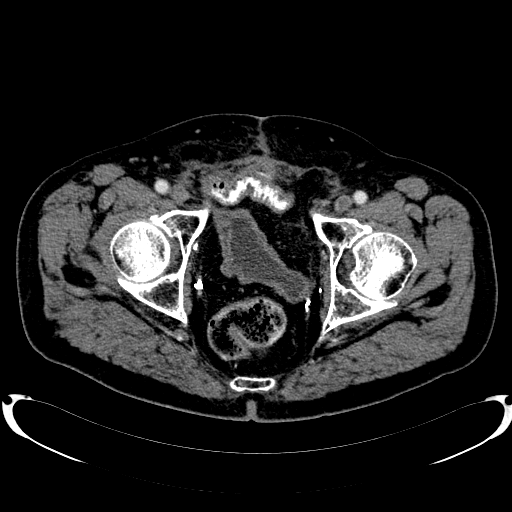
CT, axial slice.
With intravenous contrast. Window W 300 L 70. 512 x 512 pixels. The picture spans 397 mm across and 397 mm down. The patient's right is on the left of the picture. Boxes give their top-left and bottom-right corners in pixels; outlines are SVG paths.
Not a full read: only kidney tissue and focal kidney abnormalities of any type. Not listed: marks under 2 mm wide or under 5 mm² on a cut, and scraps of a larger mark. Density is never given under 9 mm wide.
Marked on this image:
This slice is roughly 16 cm below the level of the kidneys and shows no kidney.